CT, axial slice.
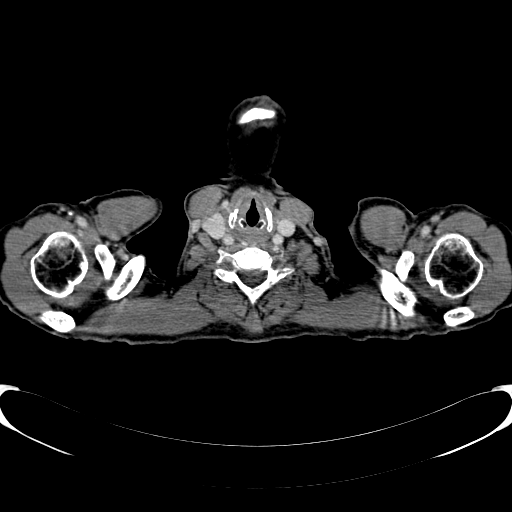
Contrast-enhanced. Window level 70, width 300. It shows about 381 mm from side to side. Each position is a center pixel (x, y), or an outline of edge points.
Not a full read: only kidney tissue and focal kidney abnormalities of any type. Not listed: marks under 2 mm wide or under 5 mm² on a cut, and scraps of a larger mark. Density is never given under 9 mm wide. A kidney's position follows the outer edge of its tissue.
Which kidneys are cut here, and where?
No kidney is on this slice, which lies roughly 26 cm above the level of the kidneys.
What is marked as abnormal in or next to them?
None.